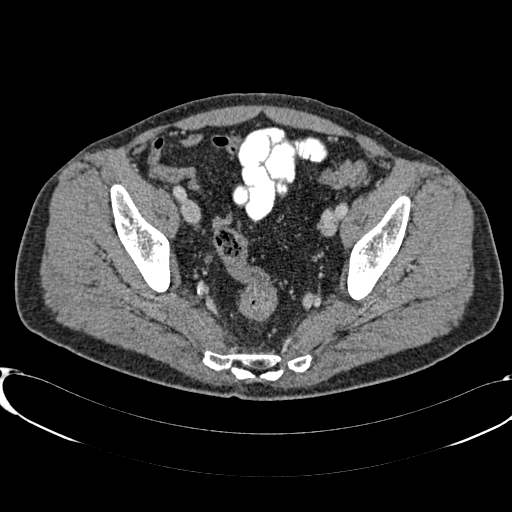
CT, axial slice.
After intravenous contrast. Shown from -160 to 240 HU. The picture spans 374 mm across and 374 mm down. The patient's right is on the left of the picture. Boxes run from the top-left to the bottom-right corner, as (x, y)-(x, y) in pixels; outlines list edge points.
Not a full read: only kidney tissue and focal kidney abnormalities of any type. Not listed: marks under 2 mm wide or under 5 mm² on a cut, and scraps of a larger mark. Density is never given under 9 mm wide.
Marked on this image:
The slice lies below the level of the kidneys, by roughly 14 cm; no kidney tissue is cut.